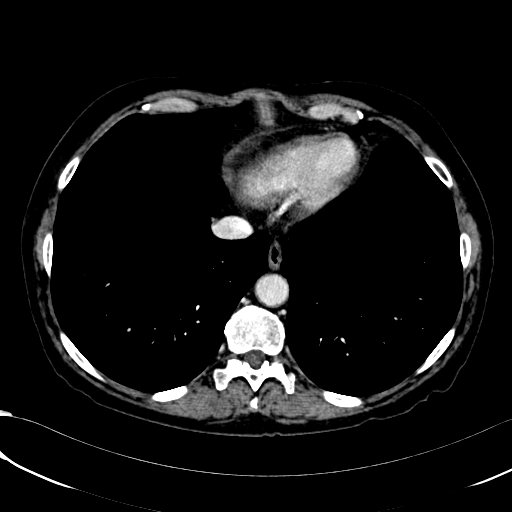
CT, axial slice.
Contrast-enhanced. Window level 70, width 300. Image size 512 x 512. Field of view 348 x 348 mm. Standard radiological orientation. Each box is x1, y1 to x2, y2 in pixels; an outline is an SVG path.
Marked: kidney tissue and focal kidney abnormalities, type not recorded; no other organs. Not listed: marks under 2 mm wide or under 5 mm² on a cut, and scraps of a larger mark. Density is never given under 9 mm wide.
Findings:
The slice lies above the level of the kidneys, by about 6 cm; no kidney tissue is cut.